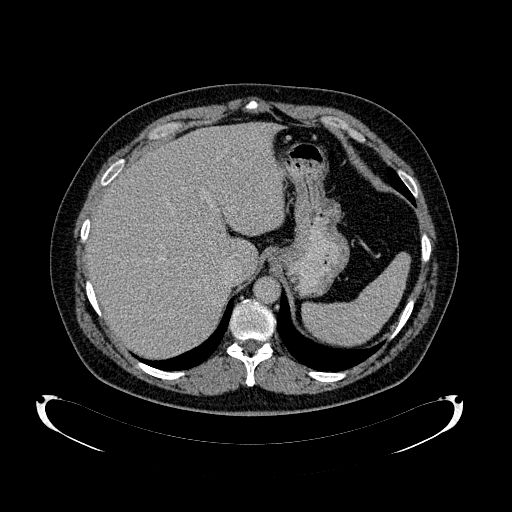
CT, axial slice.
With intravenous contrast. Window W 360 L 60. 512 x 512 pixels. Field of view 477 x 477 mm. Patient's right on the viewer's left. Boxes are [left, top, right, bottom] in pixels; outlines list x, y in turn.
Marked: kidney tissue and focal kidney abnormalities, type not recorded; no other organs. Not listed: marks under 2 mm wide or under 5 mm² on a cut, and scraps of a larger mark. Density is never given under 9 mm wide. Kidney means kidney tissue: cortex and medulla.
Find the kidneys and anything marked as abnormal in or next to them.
This slice is about 4 cm above the level of the kidneys and shows no kidney.